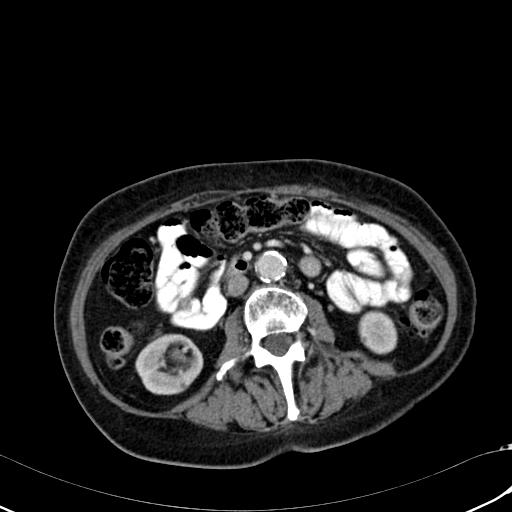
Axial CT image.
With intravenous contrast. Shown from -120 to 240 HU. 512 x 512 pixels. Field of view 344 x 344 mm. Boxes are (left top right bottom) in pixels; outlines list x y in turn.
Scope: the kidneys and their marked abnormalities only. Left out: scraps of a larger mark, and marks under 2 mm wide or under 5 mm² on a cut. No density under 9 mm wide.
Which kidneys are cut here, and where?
The right renal parenchyma is at (135 333 205 396). Left kidney tissue: (357 309 399 356), cut through its lower pole.
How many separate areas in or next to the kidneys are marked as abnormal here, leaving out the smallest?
One.
- Focal lesion of the right kidney, at (179 382 187 389); under 5 mm on this cut.